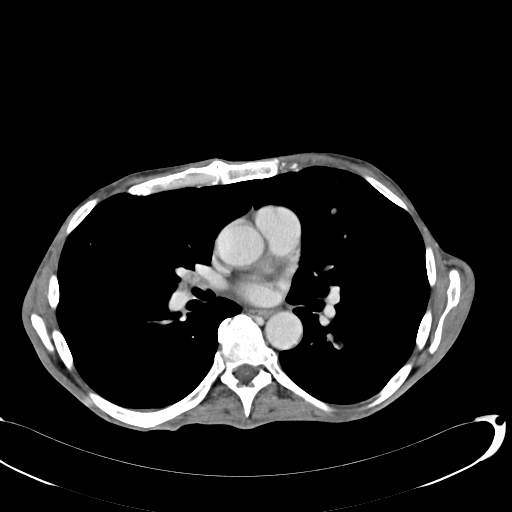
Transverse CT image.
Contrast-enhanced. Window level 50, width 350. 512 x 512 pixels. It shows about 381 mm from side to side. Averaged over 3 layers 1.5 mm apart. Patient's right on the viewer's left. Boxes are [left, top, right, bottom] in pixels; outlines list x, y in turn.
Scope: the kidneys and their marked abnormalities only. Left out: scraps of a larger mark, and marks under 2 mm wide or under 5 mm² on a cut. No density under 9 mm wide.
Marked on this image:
This slice is about 18 cm above the level of the kidney and shows no kidney.